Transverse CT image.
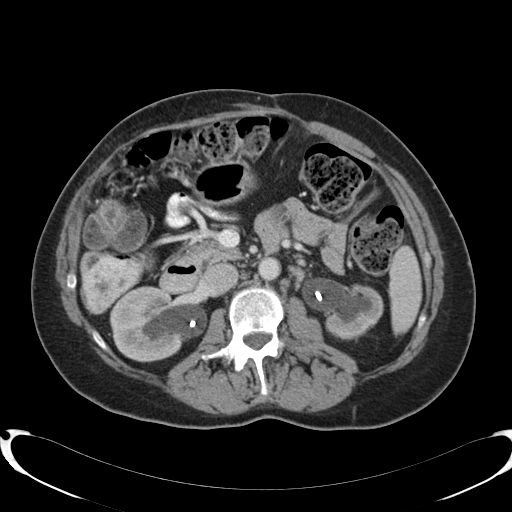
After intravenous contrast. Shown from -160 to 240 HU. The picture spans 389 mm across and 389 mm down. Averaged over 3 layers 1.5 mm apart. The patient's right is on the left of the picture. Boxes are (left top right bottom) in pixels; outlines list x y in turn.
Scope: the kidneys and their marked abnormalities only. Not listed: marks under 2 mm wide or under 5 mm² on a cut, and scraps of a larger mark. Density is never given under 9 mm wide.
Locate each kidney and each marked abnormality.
Right kidney tissue: (108 285 184 363). The left renal parenchyma is at (323 285 386 341), at the level of its middle third.
No focal abnormality is marked in either kidney on this image.